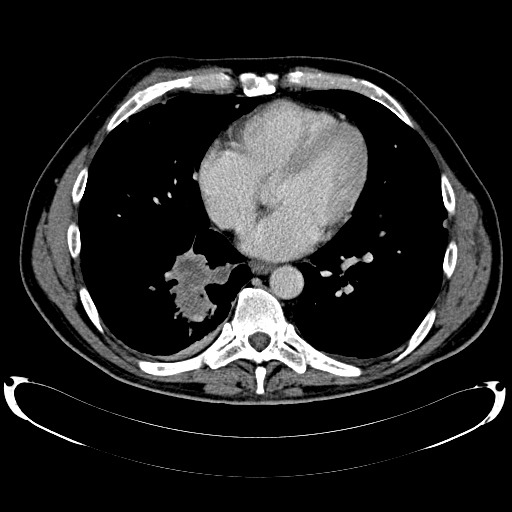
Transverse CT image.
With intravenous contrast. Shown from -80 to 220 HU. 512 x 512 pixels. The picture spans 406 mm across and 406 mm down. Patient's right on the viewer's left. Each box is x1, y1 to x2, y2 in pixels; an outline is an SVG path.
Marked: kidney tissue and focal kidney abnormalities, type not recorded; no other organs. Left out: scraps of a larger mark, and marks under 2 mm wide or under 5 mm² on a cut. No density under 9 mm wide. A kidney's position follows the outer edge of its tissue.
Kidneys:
No kidney is on this slice, which lies roughly 10 cm above the level of the kidneys.